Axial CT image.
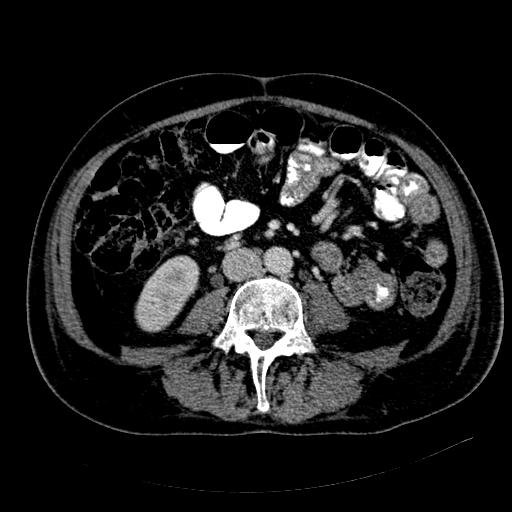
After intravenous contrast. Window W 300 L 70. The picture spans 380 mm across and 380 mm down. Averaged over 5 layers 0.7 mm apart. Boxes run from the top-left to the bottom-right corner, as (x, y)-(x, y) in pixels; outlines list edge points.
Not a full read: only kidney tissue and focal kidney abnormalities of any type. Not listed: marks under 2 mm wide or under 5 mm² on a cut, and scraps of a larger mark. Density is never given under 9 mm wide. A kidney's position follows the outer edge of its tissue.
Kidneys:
The right renal parenchyma is at (136, 255)-(200, 334); the slice crosses its lower pole. No left kidney on this image.
No focal abnormality is marked in the right kidney on this image.